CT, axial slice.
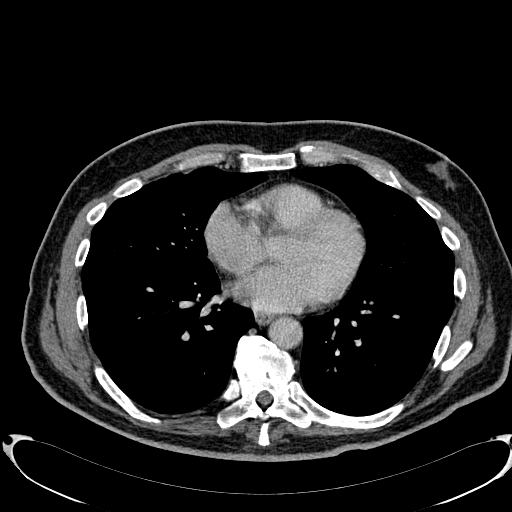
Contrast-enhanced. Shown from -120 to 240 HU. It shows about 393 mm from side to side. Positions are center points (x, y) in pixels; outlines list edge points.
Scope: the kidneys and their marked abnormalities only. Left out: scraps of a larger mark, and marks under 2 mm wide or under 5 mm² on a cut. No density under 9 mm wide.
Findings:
This slice is about 12 cm above the level of the kidneys and shows no kidney.